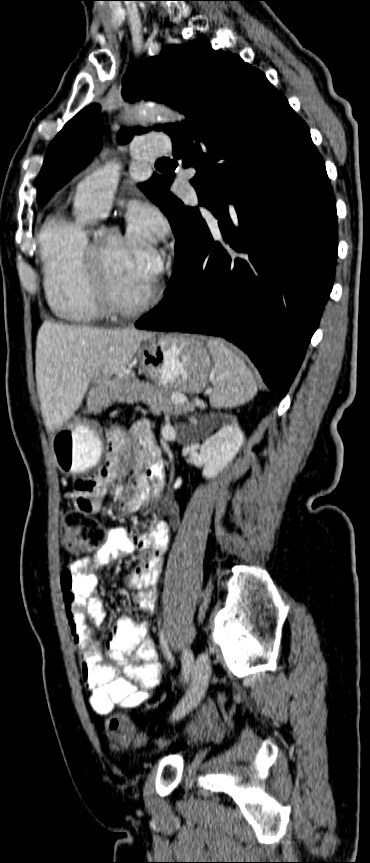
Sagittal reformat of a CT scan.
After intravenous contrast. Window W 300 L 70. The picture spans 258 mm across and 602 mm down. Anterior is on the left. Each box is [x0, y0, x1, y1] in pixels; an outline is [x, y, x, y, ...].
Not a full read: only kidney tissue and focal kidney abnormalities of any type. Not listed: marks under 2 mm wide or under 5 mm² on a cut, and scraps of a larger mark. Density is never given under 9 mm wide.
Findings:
Left kidney [199, 422, 246, 477].
No focal abnormality is marked in the left kidney on this image.